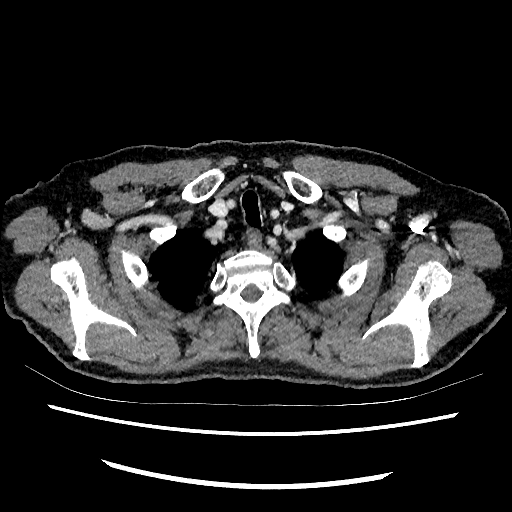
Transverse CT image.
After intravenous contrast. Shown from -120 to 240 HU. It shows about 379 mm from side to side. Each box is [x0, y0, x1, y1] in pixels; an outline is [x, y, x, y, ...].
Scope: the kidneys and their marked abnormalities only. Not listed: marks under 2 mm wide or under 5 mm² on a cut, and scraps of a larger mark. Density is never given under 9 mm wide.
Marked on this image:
This slice is roughly 27 cm above the level of the kidneys and shows no kidney.